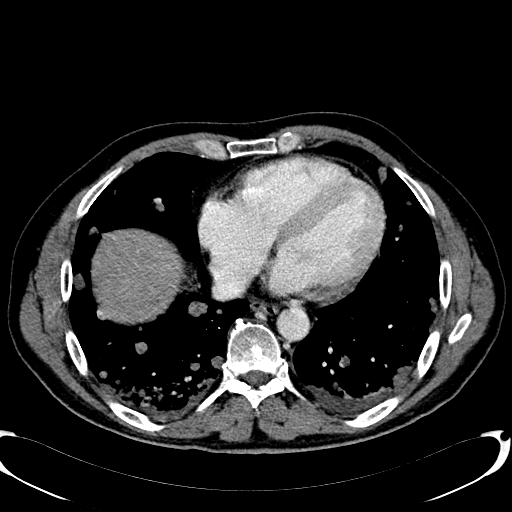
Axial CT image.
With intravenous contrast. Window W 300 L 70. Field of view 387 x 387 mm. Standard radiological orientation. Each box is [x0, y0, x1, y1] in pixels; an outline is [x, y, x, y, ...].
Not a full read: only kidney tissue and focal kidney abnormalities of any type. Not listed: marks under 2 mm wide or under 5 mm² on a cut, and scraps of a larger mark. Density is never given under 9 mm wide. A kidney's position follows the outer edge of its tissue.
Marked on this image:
The slice lies above the level of the kidney, by about 8 cm; no kidney tissue is cut.